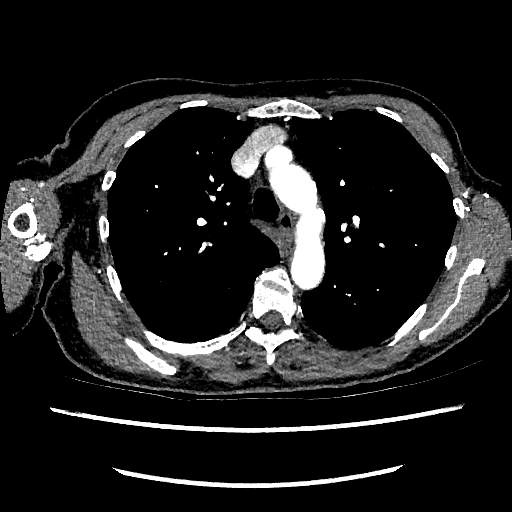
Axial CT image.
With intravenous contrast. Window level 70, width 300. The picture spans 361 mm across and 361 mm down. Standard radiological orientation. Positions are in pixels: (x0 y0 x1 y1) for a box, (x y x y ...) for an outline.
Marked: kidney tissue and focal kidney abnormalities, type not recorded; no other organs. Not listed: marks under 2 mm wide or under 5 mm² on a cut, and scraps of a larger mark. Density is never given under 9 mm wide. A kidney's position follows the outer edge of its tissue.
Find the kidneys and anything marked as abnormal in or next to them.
This slice is about 15 cm above the level of the kidneys and shows no kidney.